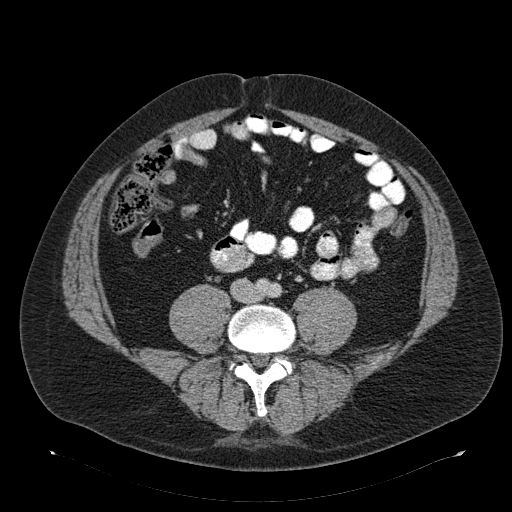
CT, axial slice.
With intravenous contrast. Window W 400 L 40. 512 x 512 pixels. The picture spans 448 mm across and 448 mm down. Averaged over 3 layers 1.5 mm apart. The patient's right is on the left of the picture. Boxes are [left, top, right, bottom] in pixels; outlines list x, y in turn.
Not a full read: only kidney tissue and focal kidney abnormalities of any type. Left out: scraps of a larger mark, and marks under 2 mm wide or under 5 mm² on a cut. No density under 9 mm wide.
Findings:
The slice lies below the level of the kidneys, by about 4 cm; no kidney tissue is cut.